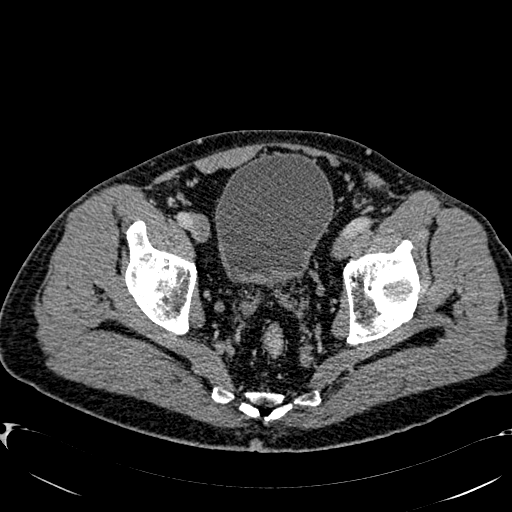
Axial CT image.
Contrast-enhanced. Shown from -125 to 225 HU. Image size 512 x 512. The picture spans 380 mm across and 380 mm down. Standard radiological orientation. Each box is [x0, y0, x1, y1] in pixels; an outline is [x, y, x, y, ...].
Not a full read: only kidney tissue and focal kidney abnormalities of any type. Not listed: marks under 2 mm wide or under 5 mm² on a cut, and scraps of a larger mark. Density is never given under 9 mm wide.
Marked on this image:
No kidney is on this slice, which lies roughly 15 cm below the level of the kidney.